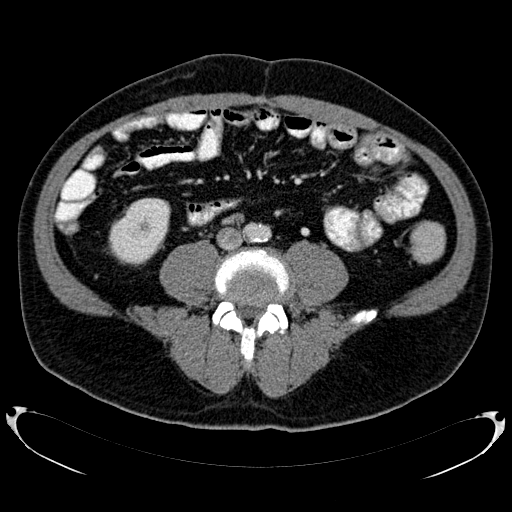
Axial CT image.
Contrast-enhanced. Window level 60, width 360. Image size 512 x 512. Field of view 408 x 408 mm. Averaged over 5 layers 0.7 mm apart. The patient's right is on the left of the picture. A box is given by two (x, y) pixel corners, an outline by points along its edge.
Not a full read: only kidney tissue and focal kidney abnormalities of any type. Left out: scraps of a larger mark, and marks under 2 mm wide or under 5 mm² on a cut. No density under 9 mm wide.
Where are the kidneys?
The right renal parenchyma is at (108, 196)-(173, 266), cut through its lower pole. No left kidney on this image.
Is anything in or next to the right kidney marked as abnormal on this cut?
No. No focal abnormality is marked in the right kidney on this image.
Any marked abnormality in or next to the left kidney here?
No.